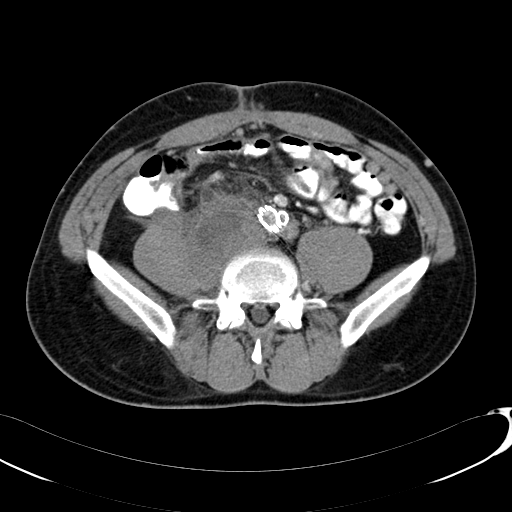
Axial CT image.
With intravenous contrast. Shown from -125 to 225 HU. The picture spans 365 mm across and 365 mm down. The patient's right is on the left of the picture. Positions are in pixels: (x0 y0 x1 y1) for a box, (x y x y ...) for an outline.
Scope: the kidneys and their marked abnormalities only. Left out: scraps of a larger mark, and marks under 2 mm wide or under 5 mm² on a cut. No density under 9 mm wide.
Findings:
This slice is about 5 cm below the level of the kidneys and shows no kidney.